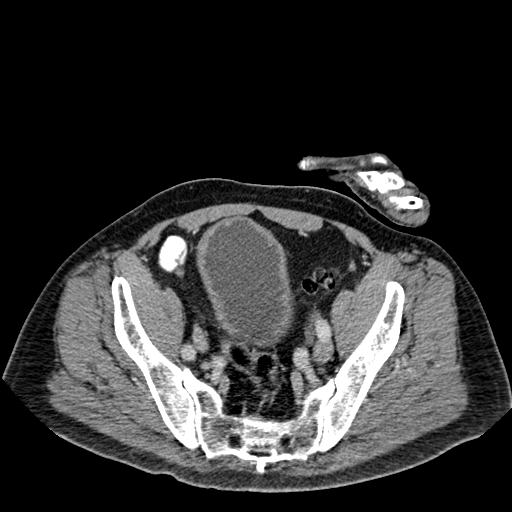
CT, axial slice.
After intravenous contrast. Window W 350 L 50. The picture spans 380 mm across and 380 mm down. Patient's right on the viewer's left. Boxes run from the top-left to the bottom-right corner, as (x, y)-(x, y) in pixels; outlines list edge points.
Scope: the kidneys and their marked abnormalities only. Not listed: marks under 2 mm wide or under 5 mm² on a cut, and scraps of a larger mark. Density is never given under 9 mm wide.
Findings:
The slice lies below the level of the kidney, by about 10 cm; no kidney tissue is cut.